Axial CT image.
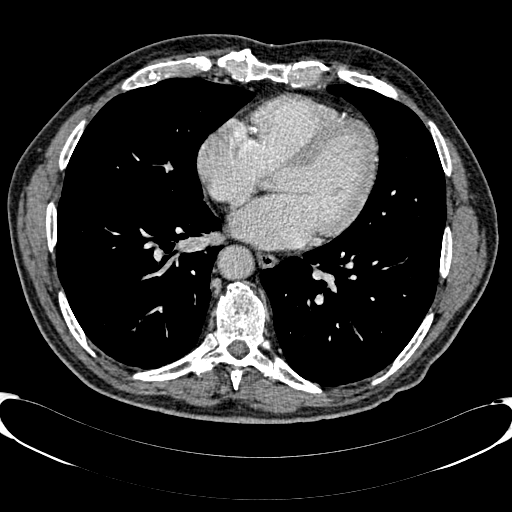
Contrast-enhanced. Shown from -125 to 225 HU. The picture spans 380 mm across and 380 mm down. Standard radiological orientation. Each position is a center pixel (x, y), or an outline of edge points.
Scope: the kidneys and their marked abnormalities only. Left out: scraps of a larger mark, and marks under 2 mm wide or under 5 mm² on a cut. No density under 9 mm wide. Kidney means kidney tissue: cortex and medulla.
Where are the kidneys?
No kidney is on this slice, which lies roughly 10 cm above the level of the kidneys.
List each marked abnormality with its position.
None.